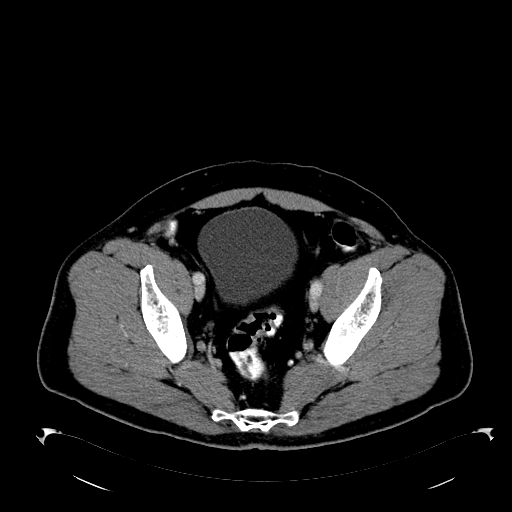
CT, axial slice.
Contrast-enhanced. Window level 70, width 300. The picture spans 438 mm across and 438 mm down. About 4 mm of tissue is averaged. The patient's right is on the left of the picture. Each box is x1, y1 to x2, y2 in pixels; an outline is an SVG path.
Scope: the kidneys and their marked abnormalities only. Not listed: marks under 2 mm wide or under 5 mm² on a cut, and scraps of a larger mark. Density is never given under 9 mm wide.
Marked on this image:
No kidney is on this slice, which lies roughly 11 cm below the level of the kidneys.